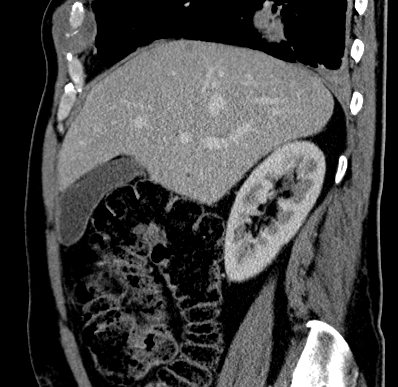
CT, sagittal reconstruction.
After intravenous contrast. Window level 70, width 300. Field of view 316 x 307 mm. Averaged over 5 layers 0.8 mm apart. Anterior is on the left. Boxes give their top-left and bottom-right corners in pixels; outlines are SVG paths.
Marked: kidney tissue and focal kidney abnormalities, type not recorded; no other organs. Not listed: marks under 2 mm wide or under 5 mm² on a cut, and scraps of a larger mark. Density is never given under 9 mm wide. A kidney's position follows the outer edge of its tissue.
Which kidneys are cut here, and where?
Right kidney x1=222 y1=139 x2=327 y2=283.
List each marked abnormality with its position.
No focal abnormality is recorded in the right kidney on this cut.